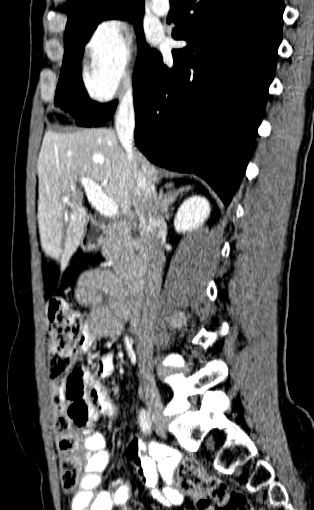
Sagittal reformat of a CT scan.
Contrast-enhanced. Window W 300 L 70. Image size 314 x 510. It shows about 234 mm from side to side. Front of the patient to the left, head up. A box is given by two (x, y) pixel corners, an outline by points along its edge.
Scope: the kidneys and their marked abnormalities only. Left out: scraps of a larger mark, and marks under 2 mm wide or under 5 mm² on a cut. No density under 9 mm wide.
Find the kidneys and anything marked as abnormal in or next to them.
Right kidney tissue: (172, 194)-(212, 234).
No abnormality is recorded in the right kidney on this cut.